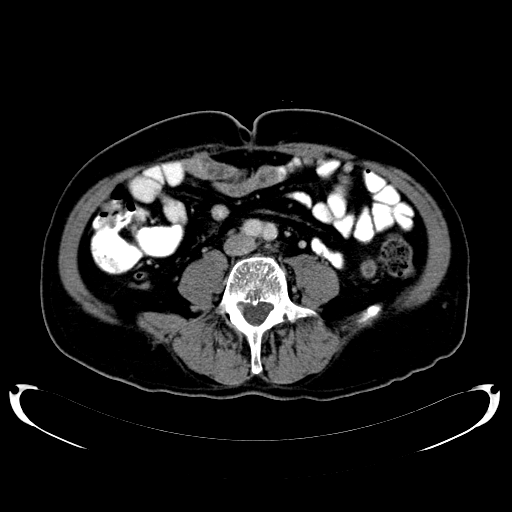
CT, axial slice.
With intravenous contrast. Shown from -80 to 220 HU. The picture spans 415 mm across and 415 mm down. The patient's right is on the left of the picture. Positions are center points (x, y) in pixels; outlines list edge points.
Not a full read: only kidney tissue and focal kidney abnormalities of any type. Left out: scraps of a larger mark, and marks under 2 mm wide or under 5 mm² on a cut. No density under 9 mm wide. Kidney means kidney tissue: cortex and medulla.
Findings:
This slice is roughly 3 cm below the level of the kidneys and shows no kidney.